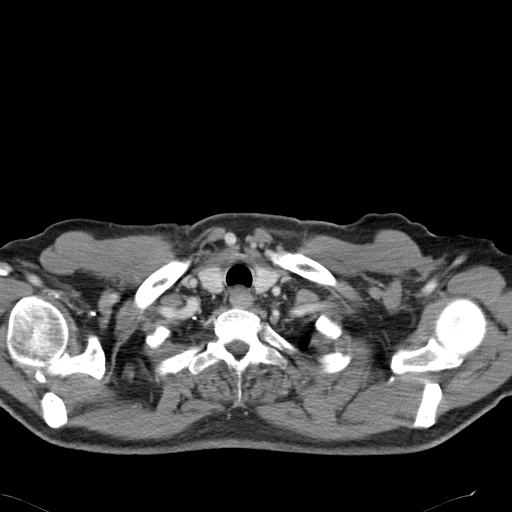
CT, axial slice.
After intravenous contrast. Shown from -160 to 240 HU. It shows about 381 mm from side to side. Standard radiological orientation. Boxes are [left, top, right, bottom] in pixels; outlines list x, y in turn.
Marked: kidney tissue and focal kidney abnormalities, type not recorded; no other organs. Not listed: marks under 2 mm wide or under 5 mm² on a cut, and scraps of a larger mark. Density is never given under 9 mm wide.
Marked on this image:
No kidney is on this slice, which lies about 25 cm above the level of the kidneys.